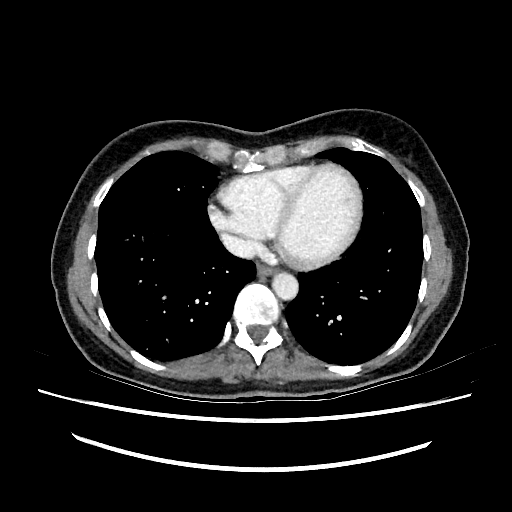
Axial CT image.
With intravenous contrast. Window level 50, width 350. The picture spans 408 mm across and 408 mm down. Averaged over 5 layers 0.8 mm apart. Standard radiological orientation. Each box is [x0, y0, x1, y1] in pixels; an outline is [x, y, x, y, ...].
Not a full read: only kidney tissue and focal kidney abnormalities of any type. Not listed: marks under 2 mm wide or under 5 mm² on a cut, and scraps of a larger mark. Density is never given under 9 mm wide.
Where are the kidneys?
The slice lies above the level of the kidneys, by roughly 6 cm; no kidney tissue is cut.
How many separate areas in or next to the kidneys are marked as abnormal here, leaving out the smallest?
None.